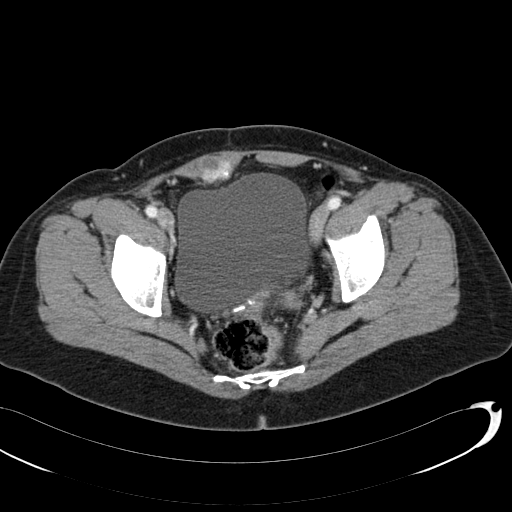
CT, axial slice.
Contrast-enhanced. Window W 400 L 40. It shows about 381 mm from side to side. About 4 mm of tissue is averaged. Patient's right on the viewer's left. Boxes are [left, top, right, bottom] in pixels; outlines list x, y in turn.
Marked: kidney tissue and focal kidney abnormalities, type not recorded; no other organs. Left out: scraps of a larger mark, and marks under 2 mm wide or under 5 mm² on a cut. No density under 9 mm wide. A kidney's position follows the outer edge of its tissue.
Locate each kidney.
The slice lies below the level of the kidneys, by roughly 12 cm; no kidney tissue is cut.
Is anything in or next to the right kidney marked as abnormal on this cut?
No.
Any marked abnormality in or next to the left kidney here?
No.